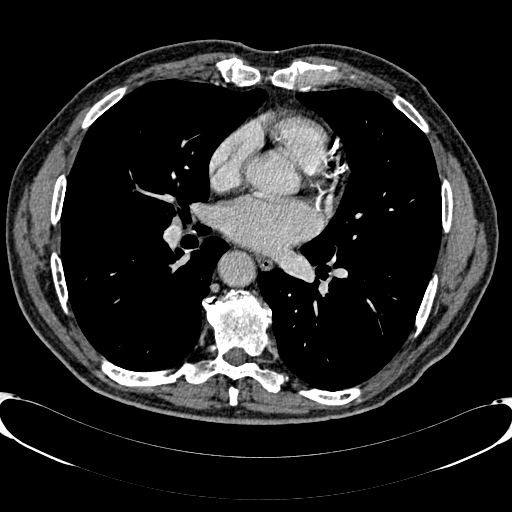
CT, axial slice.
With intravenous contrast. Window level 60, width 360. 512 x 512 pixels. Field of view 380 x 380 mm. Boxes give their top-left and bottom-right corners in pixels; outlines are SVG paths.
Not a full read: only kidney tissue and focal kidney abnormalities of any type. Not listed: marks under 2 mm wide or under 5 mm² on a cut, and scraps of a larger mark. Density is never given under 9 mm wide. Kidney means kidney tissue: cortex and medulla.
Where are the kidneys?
The slice lies above the level of the kidneys, by about 12 cm; no kidney tissue is cut.
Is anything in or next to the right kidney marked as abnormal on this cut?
No.
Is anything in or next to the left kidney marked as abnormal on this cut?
No.